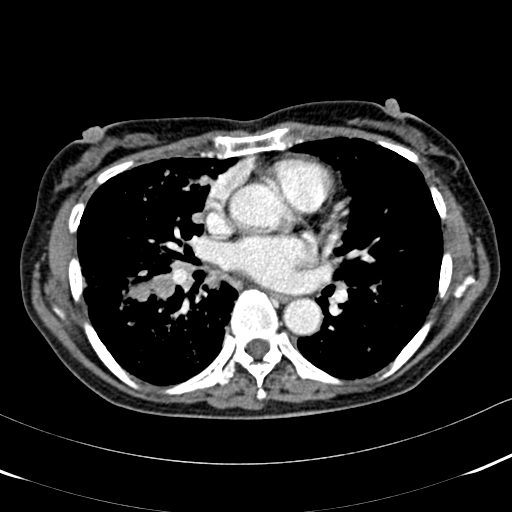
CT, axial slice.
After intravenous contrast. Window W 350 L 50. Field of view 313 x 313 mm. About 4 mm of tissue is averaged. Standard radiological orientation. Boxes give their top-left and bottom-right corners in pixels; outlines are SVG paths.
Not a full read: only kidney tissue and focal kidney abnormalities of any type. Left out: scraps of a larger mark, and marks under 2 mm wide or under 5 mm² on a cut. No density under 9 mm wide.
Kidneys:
This slice is about 10 cm above the level of the kidneys and shows no kidney.